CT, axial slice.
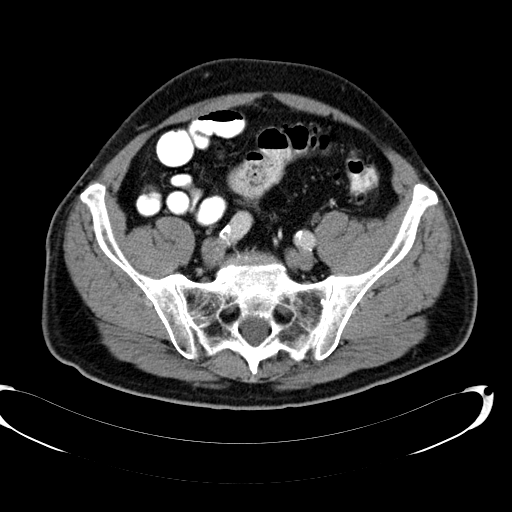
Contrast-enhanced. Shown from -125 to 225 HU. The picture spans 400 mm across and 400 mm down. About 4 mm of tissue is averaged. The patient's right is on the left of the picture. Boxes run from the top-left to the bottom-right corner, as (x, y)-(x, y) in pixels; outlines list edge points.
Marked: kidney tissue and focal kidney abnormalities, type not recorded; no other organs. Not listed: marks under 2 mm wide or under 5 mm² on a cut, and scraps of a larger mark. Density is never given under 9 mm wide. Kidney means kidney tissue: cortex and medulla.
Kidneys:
No kidney is on this slice, which lies roughly 8 cm below the level of the kidney.